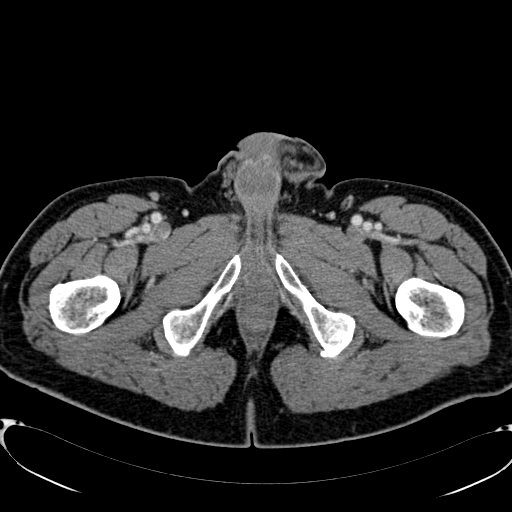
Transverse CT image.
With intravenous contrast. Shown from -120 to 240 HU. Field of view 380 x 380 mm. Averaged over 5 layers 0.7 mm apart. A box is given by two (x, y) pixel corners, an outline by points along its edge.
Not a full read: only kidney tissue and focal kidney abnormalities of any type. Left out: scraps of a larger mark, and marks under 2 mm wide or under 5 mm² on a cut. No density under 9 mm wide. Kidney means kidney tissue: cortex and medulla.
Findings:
No kidney is on this slice, which lies about 23 cm below the level of the kidney.